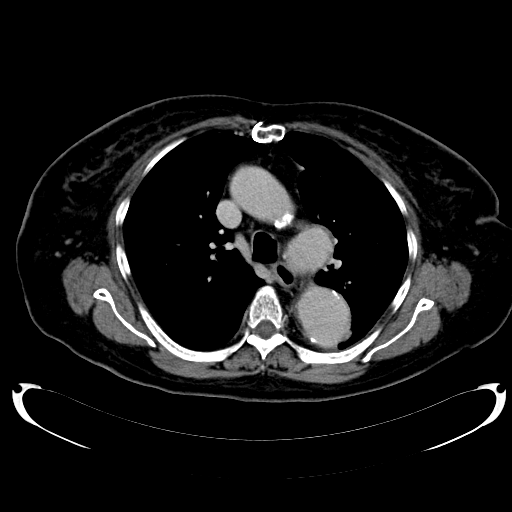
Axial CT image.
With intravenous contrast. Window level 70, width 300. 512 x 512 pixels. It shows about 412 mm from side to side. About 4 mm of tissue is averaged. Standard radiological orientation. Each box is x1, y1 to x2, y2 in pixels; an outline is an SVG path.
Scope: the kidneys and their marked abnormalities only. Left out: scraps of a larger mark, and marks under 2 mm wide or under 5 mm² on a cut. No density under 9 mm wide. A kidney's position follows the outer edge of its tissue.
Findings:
This slice is about 17 cm above the level of the kidneys and shows no kidney.